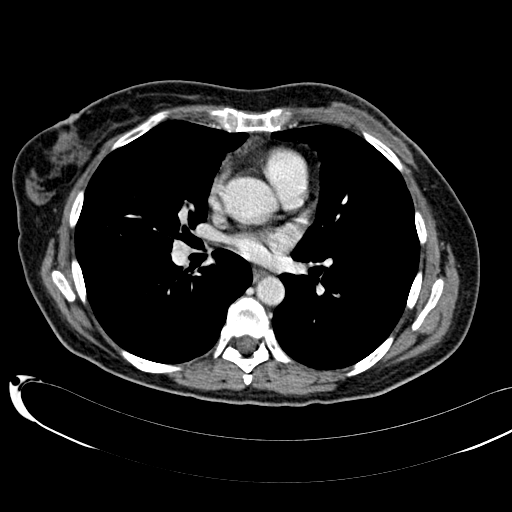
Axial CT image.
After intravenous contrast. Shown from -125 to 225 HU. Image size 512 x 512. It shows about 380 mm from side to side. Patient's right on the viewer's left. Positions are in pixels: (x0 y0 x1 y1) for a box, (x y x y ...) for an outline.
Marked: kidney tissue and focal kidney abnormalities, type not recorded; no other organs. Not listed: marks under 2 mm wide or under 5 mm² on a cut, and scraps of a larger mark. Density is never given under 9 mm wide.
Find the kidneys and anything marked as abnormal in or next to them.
This slice is about 12 cm above the level of the kidneys and shows no kidney.